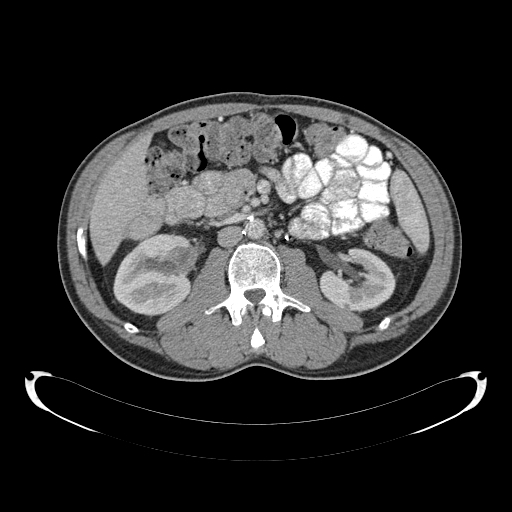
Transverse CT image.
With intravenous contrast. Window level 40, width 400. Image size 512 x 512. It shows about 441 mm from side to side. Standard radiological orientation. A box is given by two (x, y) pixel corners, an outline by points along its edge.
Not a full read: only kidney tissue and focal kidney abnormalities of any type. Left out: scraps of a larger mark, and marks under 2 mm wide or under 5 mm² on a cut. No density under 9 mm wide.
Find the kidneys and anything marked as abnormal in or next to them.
Right kidney tissue: outline (158, 235) (182, 236) (188, 239) (189, 243) (193, 247) (185, 249) (181, 247) (176, 248) (172, 256) (174, 260) (180, 263) (187, 263) (191, 260) (194, 255) (197, 256) (194, 267) (187, 274) (187, 278) (189, 281) (189, 291) (187, 296) (183, 299) (183, 301) (166, 312) (161, 312) (157, 315) (145, 315) (144, 313) (135, 312) (125, 307) (117, 300) (113, 288) (118, 268) (120, 267) (123, 259) (142, 241), cut through its middle third. Left kidney tissue: (318, 246)-(398, 313), at the level of its middle third.
Abnormality of the right kidney, anteromedial part, 21 x 15 mm, at (171, 246)-(197, 264); average density 40 HU, lower than the kidney tissue beside it (about 85 HU). Abnormality of the left kidney, posteromedial part, 7 x 5 mm, at (343, 303)-(351, 312).
Impression: two marked abnormalities on this image; the largest, on the right, measures 21 x 15 mm.